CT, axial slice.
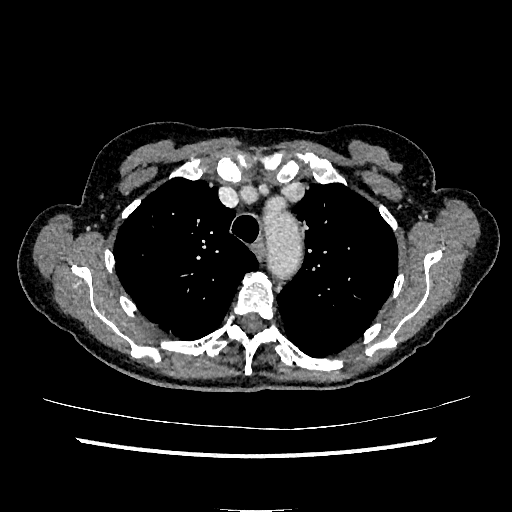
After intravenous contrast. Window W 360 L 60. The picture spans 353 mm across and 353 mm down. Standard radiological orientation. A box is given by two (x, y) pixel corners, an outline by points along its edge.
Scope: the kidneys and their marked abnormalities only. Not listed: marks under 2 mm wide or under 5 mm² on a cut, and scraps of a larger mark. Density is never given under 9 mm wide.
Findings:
The slice lies above the level of the kidneys, by about 20 cm; no kidney tissue is cut.